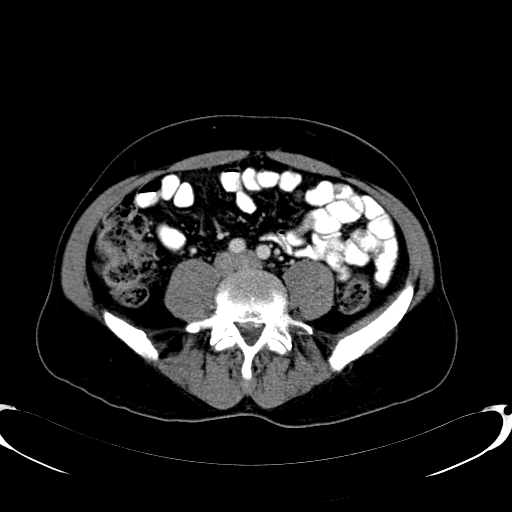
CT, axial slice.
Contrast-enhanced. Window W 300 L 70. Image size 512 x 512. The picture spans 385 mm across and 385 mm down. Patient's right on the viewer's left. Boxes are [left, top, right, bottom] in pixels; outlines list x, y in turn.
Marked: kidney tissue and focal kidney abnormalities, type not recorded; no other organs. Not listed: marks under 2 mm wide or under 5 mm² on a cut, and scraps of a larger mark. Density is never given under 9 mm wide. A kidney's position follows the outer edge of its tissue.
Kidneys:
This slice is less than 3 cm below the level of the kidneys and shows no kidney.